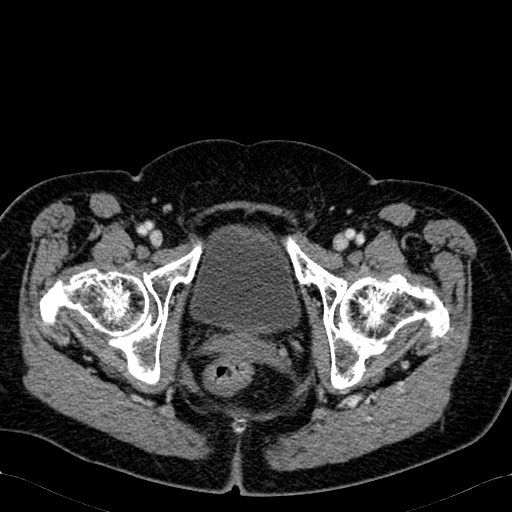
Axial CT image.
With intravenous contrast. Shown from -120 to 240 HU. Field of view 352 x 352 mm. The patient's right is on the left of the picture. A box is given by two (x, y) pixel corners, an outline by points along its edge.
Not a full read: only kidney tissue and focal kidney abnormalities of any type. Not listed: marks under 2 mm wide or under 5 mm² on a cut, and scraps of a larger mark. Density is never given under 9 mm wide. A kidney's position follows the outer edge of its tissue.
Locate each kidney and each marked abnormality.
This slice is about 17 cm below the level of the kidney and shows no kidney.